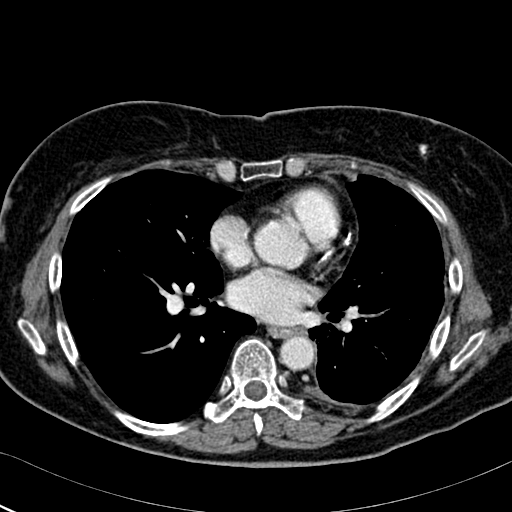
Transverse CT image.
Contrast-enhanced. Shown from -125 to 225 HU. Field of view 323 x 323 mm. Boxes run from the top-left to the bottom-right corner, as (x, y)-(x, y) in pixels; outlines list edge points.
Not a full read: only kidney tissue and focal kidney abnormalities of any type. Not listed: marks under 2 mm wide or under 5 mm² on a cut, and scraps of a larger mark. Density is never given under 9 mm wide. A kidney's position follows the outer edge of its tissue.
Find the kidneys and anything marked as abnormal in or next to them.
No kidney is on this slice, which lies about 12 cm above the level of the kidneys.